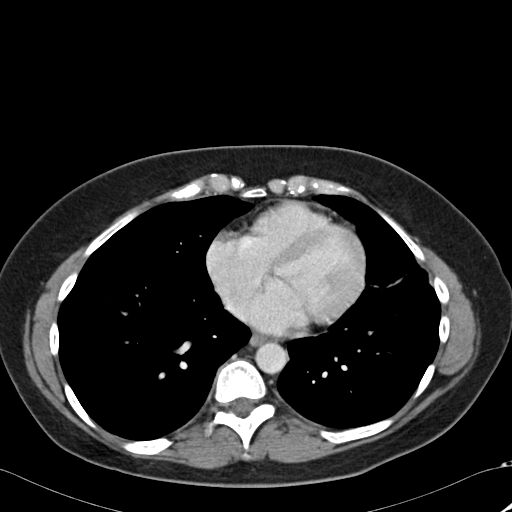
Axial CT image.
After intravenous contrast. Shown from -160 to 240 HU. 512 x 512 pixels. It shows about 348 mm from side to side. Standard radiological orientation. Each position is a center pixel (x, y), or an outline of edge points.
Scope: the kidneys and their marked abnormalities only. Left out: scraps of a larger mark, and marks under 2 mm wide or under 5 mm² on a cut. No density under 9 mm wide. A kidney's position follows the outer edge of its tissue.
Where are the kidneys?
No kidney is on this slice, which lies about 8 cm above the level of the kidneys.
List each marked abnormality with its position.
None.